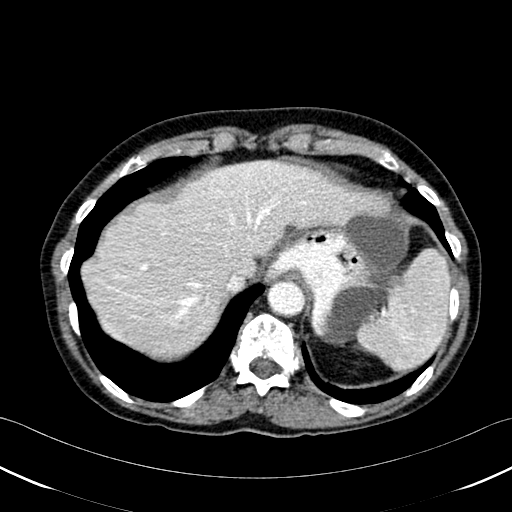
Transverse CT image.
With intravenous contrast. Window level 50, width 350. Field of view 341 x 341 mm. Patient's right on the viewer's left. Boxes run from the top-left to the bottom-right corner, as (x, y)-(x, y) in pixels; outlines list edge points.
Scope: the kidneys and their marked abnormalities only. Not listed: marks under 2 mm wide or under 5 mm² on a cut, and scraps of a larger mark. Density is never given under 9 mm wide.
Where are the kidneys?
The slice lies above the level of the kidneys, by less than 3 cm; no kidney tissue is cut.
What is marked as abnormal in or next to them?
None.